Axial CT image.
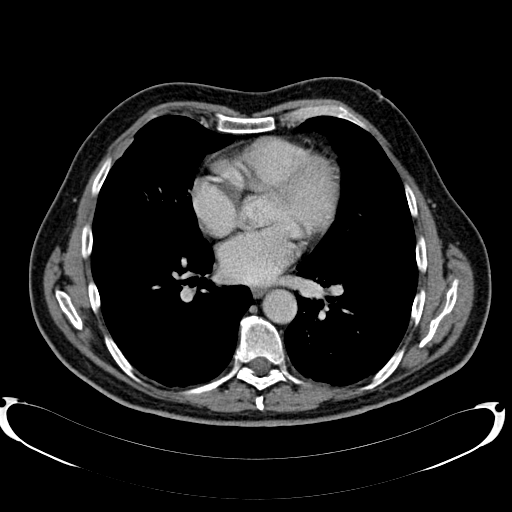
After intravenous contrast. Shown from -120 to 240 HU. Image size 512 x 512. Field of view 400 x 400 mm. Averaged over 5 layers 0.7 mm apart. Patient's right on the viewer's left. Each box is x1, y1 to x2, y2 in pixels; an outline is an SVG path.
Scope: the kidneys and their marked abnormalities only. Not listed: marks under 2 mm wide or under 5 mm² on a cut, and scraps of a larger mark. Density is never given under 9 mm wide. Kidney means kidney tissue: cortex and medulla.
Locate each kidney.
The slice lies above the level of the kidneys, by roughly 9 cm; no kidney tissue is cut.
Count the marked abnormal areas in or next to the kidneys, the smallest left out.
None.